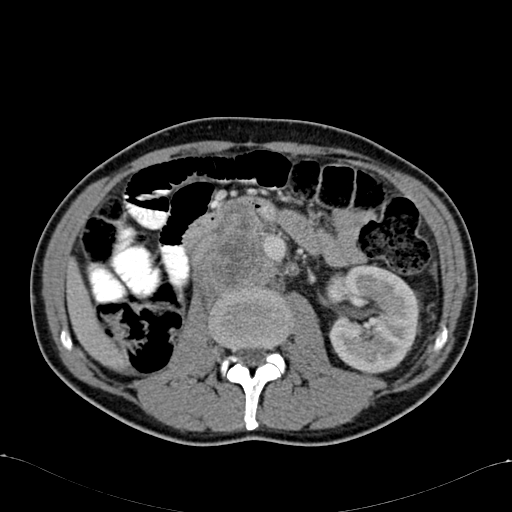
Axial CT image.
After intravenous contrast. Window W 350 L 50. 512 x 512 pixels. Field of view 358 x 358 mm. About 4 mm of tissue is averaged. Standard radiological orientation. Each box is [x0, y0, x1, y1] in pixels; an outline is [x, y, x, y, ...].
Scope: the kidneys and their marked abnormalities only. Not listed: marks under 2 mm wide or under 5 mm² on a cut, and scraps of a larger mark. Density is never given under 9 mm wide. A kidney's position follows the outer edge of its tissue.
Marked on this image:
The right kidney is absent. Left kidney tissue: outline [360, 266, 378, 266, 381, 269, 389, 270, 390, 272, 395, 273, 413, 290, 413, 292, 416, 295, 416, 298, 418, 299, 418, 332, 416, 333, 413, 345, 410, 347, 405, 359, 396, 368, 387, 370, 386, 372, 369, 373, 362, 372, 361, 370, 352, 368, 344, 360, 340, 359, 338, 354, 333, 349, 332, 341, 330, 340, 330, 329, 332, 328, 332, 325, 335, 322, 335, 320, 337, 320, 339, 317, 346, 317, 350, 322, 359, 325, 366, 335, 368, 332, 368, 328, 370, 326, 368, 325, 369, 320, 378, 319, 380, 316, 380, 308, 378, 306, 378, 303, 371, 297, 353, 297, 349, 295, 343, 302, 332, 302, 328, 297, 328, 285, 330, 279, 333, 276, 348, 275, 350, 270], at the level of its interpolar region.
The left kidney shows no marked abnormality here.